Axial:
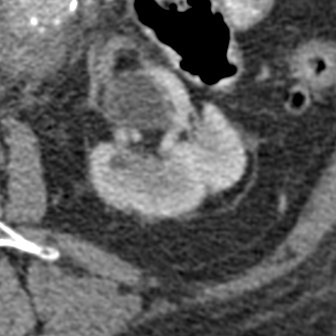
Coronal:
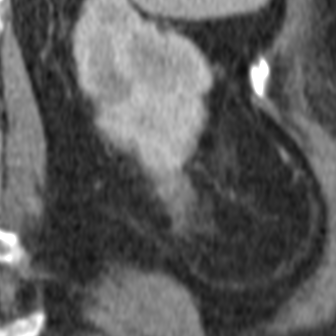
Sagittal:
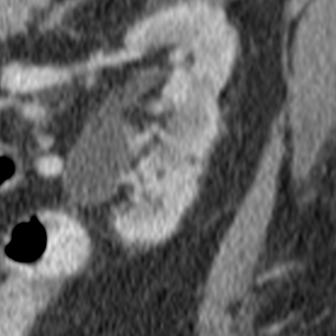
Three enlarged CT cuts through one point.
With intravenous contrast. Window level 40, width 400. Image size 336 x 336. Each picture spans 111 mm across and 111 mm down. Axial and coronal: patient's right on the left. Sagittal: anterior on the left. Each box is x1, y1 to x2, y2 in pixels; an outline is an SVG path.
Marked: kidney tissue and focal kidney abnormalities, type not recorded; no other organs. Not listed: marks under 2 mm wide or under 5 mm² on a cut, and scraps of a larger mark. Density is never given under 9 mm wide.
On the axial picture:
Left kidney tissue: outline M202 103H213L214 106L235 125L241 142L245 143V149L248 152V167L243 172L240 182L237 185L223 190L220 195H215L205 200L196 212L182 214L179 219H149L146 214H139L138 208L133 205H128L124 209H115L110 207L109 204L98 195L97 189L90 184V150L94 146L98 144H112L115 140L119 144L128 146L131 149L150 151L153 156H166L176 146L189 142L192 133L197 130V120Z, at the level of its interpolar region.
- 7 by 7 mm focal abnormality of the left kidney, medial part, at x1=105 y1=149 x2=128 y2=173.
- Focal abnormality of the left kidney, at x1=122 y1=203 x2=140 y2=216; smaller than 5 mm in this plane.
- 6 by 5 mm focal abnormality of the left kidney, lateral part, at x1=241 y1=132 x2=259 y2=153.
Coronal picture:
Left kidney tissue: outline M86 0H126L143 16L152 21H157L165 26H169L179 34L187 36L189 40L197 46L210 64L213 73V83L205 100V121L196 150L187 164L185 172L187 195L177 202L170 198L161 196L152 175L144 169L139 161L137 156L138 150L136 148L123 147L113 142L103 132L97 113V105L79 84L74 35L78 18Z.
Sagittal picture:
Left kidney tissue: outline M179 0H201L212 6H219L224 9L226 18L232 24L236 34L235 61L230 77L219 96V109L221 112L219 137L212 146L206 150L209 154L202 168L199 187L193 204L187 209L180 226L166 241L153 246H130L115 232L113 218L120 208L128 206L131 203V199L135 197L141 196L145 206H159L161 204L158 199L152 198L144 192L139 173V159L154 141L158 129L166 122L167 117L163 110V93L170 83L173 68L193 59L183 49L170 44H165L149 53H126L123 51L124 40L127 31L139 18L159 7Z.
Focal abnormality of the left kidney, 7 by 4 mm, at x1=140 y1=192 x2=164 y2=209.
Focal abnormality of the left kidney, at x1=154 y1=169 x2=167 y2=181; smaller than 5 mm in this plane.
Left renal focal abnormality, at x1=185 y1=151 x2=199 y2=168; under 5 mm on this cut.